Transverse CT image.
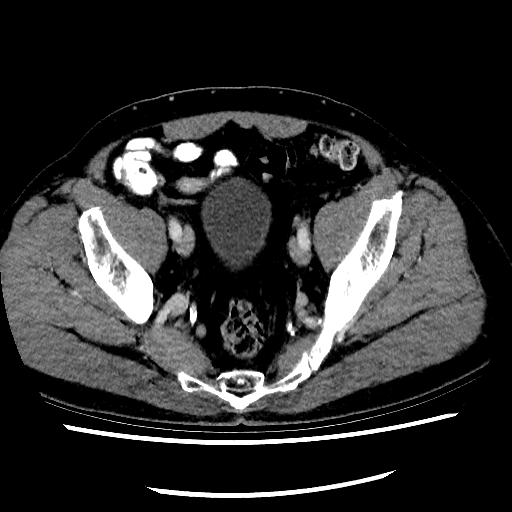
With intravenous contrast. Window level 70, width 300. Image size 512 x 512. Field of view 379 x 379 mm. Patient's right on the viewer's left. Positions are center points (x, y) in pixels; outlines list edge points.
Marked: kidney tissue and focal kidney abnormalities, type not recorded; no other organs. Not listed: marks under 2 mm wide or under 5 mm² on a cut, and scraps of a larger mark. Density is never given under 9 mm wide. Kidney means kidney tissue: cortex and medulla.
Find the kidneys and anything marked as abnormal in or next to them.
This slice is roughly 13 cm below the level of the kidneys and shows no kidney.